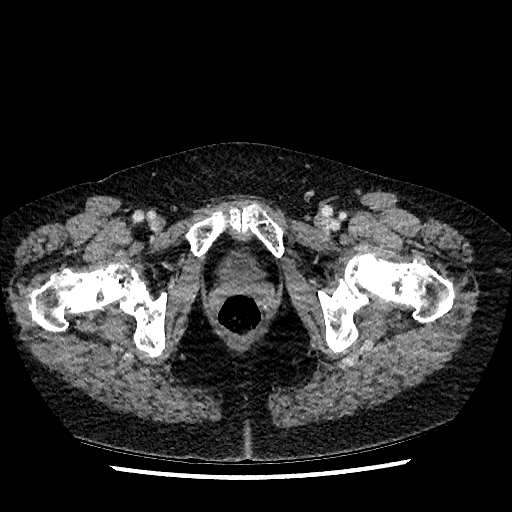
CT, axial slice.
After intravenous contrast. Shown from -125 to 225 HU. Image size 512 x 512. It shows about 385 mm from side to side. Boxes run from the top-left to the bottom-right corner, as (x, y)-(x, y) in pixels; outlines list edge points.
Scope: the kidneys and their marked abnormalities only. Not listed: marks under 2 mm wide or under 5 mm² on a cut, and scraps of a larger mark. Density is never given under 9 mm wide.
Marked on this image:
This slice is roughly 20 cm below the level of the kidneys and shows no kidney.